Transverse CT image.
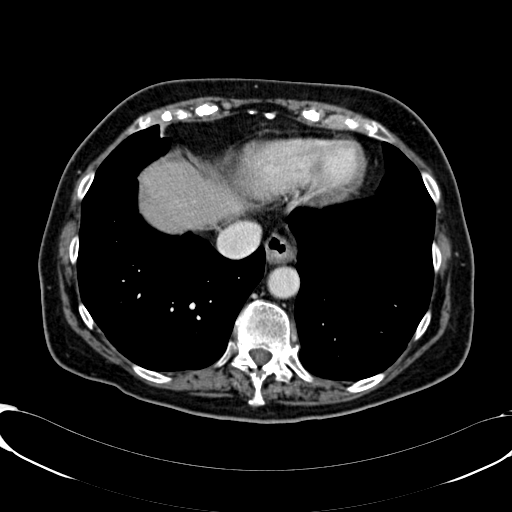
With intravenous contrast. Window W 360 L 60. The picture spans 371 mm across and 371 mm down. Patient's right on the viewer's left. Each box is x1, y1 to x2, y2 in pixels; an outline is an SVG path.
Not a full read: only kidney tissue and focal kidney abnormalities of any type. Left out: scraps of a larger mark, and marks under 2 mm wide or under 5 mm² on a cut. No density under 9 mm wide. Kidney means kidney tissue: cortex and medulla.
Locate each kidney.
This slice is roughly 3 cm above the level of the kidneys and shows no kidney.
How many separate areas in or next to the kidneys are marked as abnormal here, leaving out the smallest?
None.